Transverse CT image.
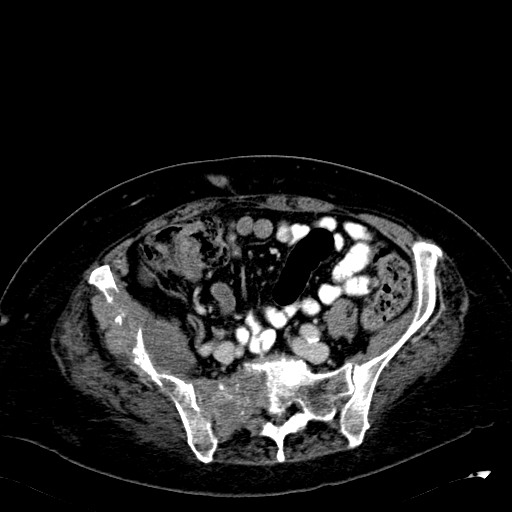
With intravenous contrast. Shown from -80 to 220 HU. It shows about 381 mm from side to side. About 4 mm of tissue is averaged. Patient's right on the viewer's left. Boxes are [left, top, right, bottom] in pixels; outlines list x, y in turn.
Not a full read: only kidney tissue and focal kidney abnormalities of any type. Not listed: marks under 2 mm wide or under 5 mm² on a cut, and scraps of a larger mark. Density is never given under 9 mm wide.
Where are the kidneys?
The slice lies below the level of the kidneys, by roughly 5 cm; no kidney tissue is cut.
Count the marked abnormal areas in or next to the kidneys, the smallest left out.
None.